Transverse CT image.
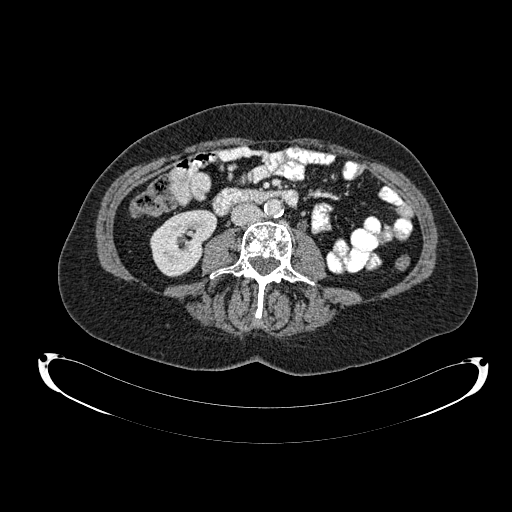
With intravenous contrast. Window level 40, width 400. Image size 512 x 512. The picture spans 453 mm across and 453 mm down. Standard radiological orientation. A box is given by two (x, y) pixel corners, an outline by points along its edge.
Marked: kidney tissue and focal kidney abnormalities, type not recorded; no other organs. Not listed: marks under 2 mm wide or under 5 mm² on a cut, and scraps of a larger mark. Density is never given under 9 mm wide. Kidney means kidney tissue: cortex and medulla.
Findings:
Right kidney (149, 208)-(219, 278). The left kidney is not seen on this cut.
No abnormality is recorded in the right kidney on this cut.